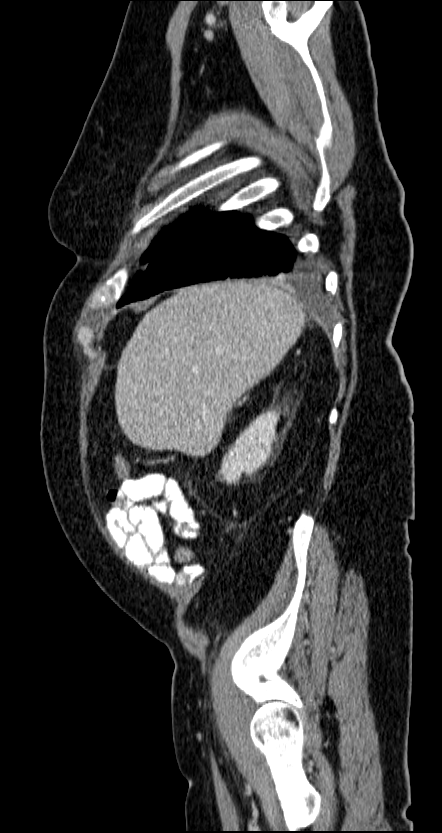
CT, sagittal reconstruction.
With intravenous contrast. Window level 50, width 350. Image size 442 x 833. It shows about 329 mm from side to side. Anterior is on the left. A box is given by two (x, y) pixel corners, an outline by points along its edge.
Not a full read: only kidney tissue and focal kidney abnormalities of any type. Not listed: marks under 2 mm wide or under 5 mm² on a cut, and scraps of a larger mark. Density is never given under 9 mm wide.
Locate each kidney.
Left kidney tissue: outline (277, 408) (282, 410) (282, 415) (279, 420) (278, 429) (276, 431) (274, 449) (272, 451) (268, 463) (255, 476) (245, 476) (241, 482) (235, 486) (227, 486) (223, 484) (218, 475) (218, 470) (220, 468) (222, 458) (231, 445) (235, 442) (237, 436) (253, 419) (258, 417) (261, 413) (264, 413) (269, 409).
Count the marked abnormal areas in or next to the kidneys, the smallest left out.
None.
The left kidney shows no marked abnormality here.